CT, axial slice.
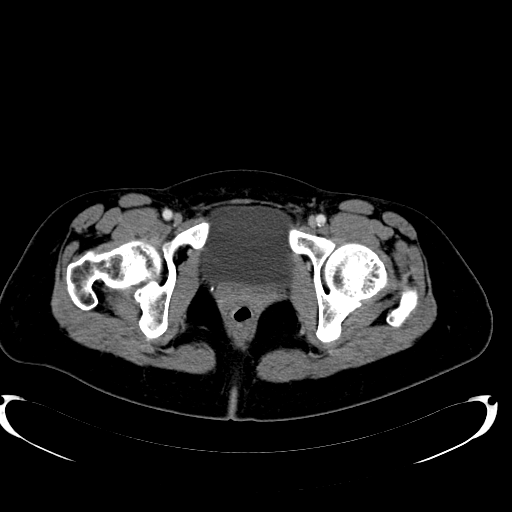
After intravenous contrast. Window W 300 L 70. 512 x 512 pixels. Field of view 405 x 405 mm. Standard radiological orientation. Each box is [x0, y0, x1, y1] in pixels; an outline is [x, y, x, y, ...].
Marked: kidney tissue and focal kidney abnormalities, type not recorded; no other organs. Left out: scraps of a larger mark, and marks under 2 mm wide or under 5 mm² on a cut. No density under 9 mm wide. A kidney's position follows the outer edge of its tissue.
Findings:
No kidney is on this slice, which lies roughly 19 cm below the level of the kidney.